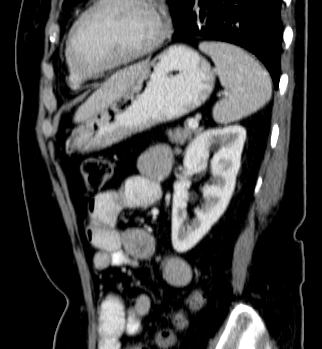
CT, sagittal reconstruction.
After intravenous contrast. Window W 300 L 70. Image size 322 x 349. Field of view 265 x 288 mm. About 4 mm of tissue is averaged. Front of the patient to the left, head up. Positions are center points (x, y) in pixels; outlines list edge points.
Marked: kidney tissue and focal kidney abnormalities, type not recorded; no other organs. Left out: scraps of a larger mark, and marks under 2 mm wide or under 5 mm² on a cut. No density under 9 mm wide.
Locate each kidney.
Left kidney tissue: outline (235, 125) (242, 126) (245, 129) (246, 138) (243, 151) (241, 153) (240, 167) (237, 180) (235, 182) (233, 195) (221, 217) (200, 241) (191, 249) (178, 253) (174, 249) (171, 240) (171, 213) (174, 195) (174, 185) (177, 180) (181, 180) (184, 184) (188, 184) (187, 221) (189, 223) (193, 219) (195, 215) (195, 210) (198, 208) (204, 199) (203, 188) (205, 184) (208, 183) (211, 179) (211, 160) (214, 157) (217, 150) (215, 148) (211, 149) (205, 169) (186, 170) (183, 167) (183, 160) (187, 148) (195, 137) (206, 129) (214, 129) (223, 126).
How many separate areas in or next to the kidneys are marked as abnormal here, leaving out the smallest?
None.
No focal abnormality is marked in the left kidney on this image.